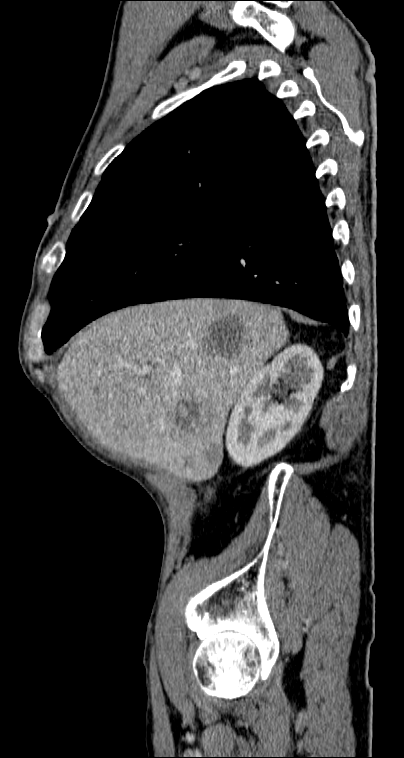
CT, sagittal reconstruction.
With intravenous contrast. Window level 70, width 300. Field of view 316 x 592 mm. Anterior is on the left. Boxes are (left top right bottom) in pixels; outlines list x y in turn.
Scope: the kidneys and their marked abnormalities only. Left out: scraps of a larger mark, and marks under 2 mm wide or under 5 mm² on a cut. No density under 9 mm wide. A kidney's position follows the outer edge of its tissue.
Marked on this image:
Right kidney tissue: outline (299 342 302 344 307 344 317 355 323 367 321 386 314 399 314 403 310 409 309 417 305 420 299 433 291 439 291 441 284 449 272 457 269 457 258 465 245 468 240 465 237 465 231 460 226 447 227 427 229 425 235 404 238 402 246 384 256 372 259 371 262 367 268 365 277 355 279 355 286 348).
No focal abnormality is marked in the right kidney on this image.